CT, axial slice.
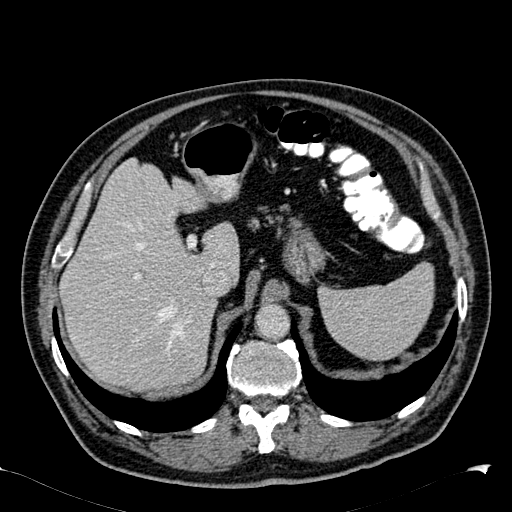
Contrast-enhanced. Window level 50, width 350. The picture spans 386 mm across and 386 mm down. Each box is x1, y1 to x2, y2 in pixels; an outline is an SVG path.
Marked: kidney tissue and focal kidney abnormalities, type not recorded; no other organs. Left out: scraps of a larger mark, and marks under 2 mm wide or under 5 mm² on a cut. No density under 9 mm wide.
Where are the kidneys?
No kidney is on this slice, which lies roughly 3 cm above the level of the kidney.
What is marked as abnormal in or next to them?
None.